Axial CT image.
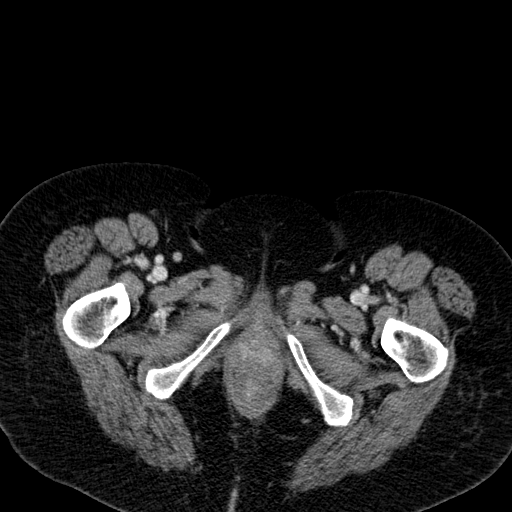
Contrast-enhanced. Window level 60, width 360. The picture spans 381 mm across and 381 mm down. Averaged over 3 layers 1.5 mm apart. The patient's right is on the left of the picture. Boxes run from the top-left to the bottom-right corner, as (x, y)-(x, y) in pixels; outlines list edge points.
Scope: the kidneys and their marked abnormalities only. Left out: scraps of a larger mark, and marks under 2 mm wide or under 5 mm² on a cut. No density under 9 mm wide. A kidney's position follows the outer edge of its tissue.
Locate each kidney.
This slice is roughly 20 cm below the level of the kidneys and shows no kidney.
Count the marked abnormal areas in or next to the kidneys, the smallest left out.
None.